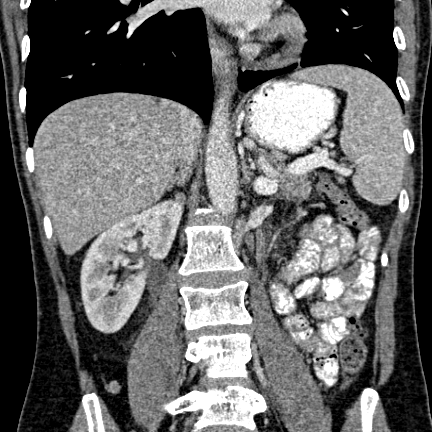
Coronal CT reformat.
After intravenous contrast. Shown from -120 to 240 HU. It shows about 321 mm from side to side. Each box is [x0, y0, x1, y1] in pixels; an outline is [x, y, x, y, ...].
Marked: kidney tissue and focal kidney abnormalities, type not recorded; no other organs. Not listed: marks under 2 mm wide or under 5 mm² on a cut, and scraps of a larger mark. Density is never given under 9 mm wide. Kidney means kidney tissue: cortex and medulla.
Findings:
Right kidney tissue: [79, 198, 184, 336]. No left kidney on this image.
The right kidney shows no marked focal abnormality here.